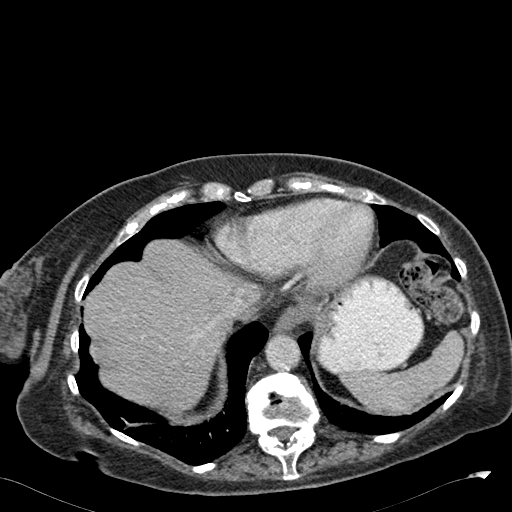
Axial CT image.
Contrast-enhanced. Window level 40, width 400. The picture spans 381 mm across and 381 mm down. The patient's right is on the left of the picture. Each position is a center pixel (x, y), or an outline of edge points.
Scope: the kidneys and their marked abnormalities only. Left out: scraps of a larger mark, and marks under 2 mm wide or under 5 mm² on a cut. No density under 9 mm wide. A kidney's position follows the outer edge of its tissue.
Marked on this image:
No kidney is on this slice, which lies less than 3 cm above the level of the kidneys.